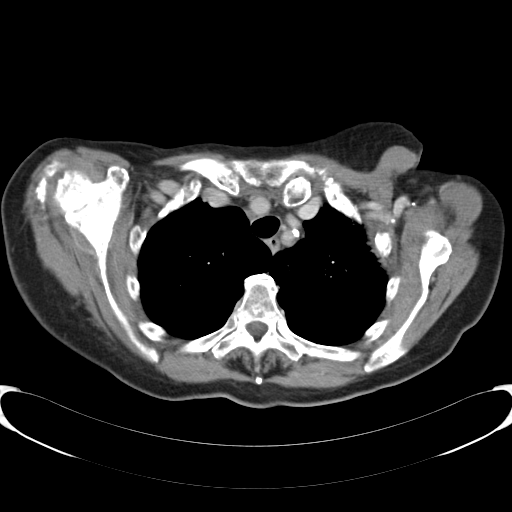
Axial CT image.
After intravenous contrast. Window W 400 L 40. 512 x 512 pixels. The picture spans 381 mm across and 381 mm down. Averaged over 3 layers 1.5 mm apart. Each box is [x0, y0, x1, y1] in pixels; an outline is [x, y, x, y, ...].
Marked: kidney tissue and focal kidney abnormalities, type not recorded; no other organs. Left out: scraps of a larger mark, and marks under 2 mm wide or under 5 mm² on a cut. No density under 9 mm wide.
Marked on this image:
The slice lies above the level of the kidneys, by roughly 16 cm; no kidney tissue is cut.